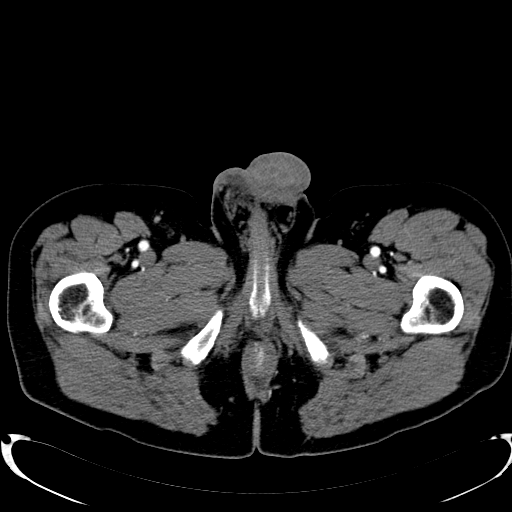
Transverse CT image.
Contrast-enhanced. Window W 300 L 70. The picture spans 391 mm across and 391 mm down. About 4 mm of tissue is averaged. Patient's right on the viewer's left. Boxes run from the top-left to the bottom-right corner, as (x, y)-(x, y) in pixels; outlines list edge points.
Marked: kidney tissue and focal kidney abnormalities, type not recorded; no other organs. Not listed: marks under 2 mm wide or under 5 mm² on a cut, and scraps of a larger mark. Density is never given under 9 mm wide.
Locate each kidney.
The slice lies below the level of the kidney, by roughly 23 cm; no kidney tissue is cut.
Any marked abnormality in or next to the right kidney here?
No.
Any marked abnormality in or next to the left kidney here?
No.